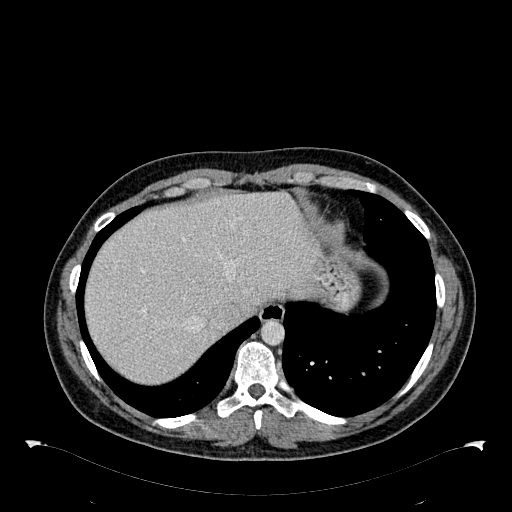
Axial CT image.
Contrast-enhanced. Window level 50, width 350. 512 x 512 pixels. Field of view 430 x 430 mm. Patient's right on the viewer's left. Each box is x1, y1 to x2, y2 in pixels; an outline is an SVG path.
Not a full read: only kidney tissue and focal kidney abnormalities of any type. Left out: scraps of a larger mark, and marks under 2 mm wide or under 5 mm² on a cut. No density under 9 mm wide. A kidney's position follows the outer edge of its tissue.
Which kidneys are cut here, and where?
The slice lies above the level of the kidneys, by about 5 cm; no kidney tissue is cut.
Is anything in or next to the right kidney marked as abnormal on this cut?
No.
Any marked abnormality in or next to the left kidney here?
No.